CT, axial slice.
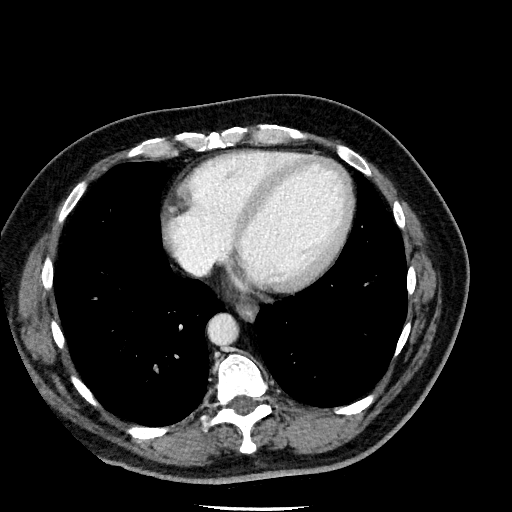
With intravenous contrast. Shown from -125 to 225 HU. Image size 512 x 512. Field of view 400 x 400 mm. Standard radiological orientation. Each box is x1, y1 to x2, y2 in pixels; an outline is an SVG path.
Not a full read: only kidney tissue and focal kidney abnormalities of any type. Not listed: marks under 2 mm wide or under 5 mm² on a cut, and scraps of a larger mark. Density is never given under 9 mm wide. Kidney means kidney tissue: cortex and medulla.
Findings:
The slice lies above the level of the kidney, by roughly 5 cm; no kidney tissue is cut.